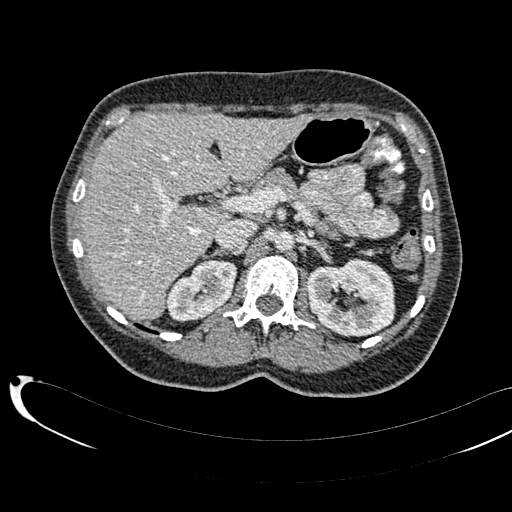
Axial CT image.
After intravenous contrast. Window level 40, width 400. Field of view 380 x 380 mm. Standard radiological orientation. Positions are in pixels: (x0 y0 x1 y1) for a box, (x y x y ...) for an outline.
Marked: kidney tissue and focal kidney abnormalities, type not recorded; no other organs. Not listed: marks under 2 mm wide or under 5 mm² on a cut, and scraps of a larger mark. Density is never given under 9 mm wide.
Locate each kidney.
Right kidney tissue: outline (210 261 222 261 236 265 236 276 230 298 224 304 219 306 203 318 178 321 170 314 168 308 168 296 172 286 180 279 187 279 192 276 195 267), at the level of its upper third. Left kidney tissue: outline (350 261 362 261 379 267 390 278 393 284 393 320 387 326 384 327 384 329 374 332 371 335 351 336 335 333 332 329 334 328 332 327 327 326 320 321 316 313 310 307 310 299 308 293 309 277 314 272 319 270 319 268 332 267 340 270).
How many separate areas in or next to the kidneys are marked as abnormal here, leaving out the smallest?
None.
No focal abnormality is marked in either kidney on this image.